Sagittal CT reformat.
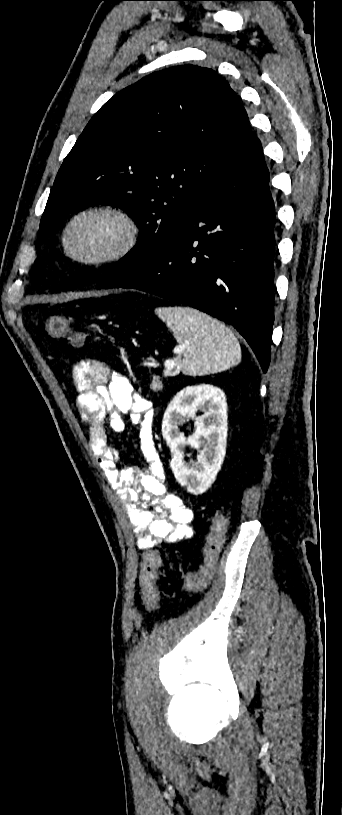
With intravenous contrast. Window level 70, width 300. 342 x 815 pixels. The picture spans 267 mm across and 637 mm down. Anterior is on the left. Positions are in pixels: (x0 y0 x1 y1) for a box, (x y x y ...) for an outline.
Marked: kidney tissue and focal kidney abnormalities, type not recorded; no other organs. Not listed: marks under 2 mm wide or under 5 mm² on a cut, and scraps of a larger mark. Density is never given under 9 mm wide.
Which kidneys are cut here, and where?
Left kidney (160 382 230 497).
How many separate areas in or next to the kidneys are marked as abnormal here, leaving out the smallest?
None.
No focal abnormality is marked in the left kidney on this image.